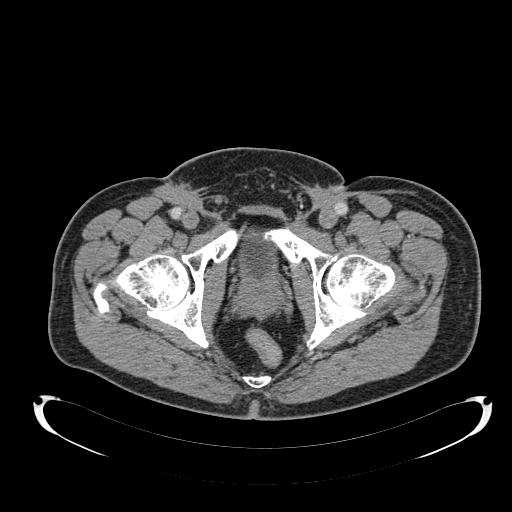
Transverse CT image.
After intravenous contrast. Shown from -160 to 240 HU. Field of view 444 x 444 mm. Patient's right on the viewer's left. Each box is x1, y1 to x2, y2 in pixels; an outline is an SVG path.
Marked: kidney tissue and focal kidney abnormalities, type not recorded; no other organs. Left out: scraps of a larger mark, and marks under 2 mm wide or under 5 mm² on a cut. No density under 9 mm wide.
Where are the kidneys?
This slice is about 18 cm below the level of the kidneys and shows no kidney.
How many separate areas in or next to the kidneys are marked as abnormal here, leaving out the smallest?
None.